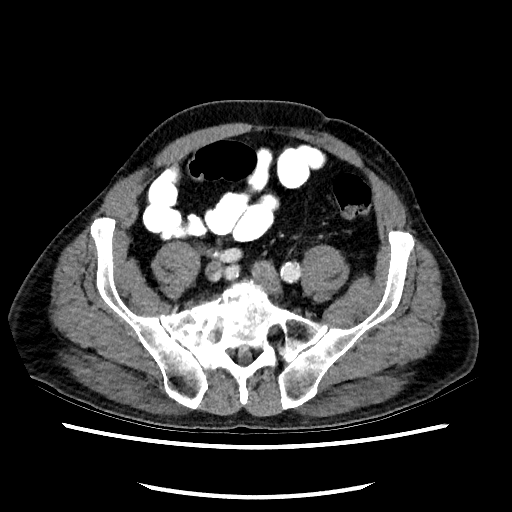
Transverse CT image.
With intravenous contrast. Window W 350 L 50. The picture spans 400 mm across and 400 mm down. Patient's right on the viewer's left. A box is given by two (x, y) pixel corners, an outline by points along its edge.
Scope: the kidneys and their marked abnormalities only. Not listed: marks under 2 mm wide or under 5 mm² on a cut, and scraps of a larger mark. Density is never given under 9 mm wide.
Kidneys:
No kidney is on this slice, which lies about 9 cm below the level of the kidneys.